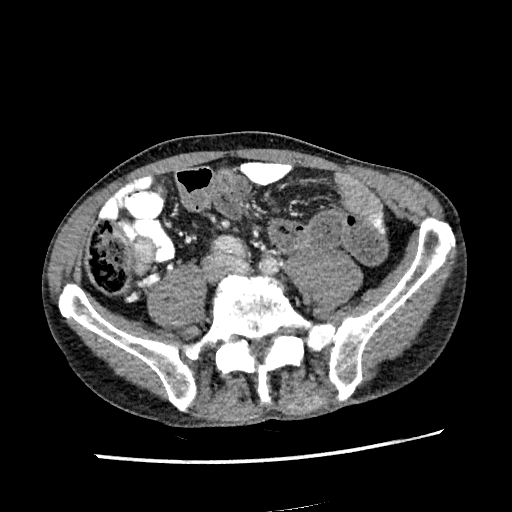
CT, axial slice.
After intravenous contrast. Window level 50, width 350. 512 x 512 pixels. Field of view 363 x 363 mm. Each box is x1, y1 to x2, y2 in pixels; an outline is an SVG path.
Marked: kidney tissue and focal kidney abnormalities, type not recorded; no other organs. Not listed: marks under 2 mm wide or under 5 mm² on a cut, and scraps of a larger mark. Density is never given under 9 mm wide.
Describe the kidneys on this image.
No kidney is on this slice, which lies about 3 cm below the level of the kidneys.